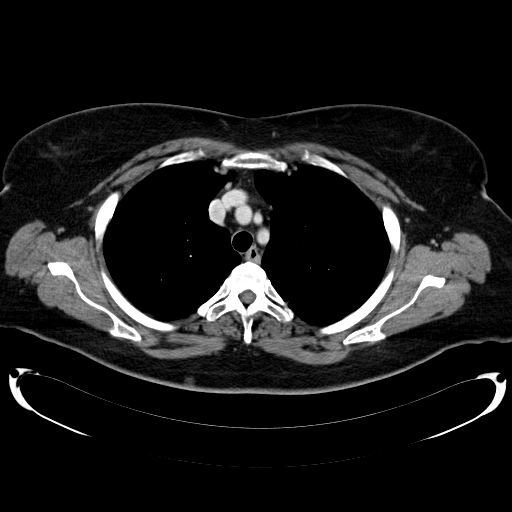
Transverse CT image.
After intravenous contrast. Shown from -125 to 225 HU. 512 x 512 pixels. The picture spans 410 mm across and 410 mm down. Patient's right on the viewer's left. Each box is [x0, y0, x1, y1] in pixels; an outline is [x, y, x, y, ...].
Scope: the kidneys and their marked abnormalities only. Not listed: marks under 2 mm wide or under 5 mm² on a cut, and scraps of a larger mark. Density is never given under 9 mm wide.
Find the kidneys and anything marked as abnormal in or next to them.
The slice lies above the level of the kidney, by roughly 27 cm; no kidney tissue is cut.